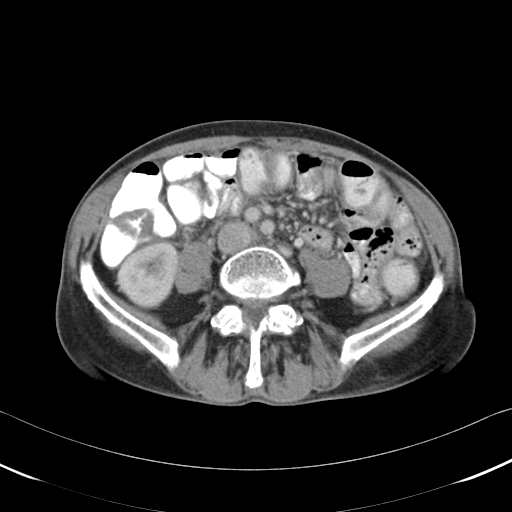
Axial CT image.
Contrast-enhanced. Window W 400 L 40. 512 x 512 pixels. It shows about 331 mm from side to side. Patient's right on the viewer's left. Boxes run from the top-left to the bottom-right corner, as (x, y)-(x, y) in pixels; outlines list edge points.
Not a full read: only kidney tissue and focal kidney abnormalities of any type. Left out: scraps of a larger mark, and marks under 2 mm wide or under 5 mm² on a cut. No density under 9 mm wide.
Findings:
Right kidney tissue: (116, 241)-(180, 308); the slice crosses its lower third. No left kidney on this image.
No abnormality is recorded in the right kidney on this cut.